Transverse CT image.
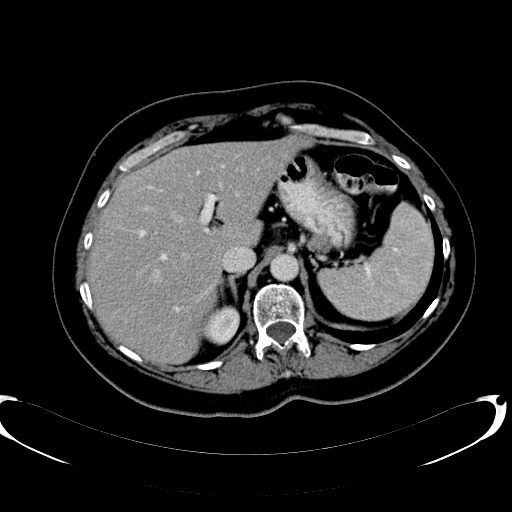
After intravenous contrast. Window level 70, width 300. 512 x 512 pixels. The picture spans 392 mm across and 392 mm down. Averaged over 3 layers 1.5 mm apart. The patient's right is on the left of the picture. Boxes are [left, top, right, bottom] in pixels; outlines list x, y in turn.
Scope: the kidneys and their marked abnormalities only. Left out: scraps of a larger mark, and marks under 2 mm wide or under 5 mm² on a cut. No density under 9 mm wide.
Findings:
Right kidney [203, 305, 242, 346], at the level of its upper pole. The left kidney is not seen on this cut.
No focal abnormality is marked in the right kidney on this image.